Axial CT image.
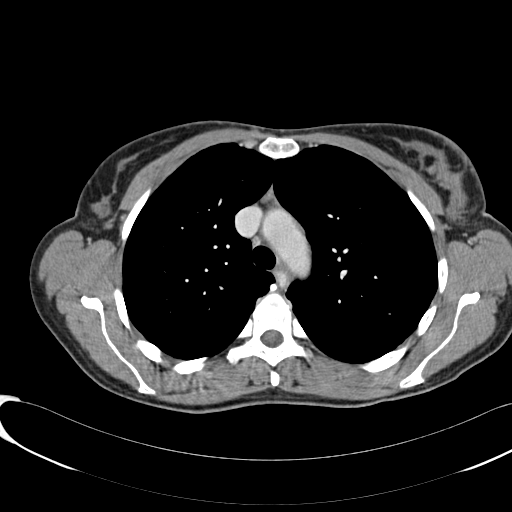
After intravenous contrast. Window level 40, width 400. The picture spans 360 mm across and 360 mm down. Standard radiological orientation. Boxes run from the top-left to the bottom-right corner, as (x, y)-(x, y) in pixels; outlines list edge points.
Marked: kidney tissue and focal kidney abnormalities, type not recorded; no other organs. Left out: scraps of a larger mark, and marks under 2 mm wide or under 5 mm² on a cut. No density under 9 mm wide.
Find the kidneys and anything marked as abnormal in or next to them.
The slice lies above the level of the kidneys, by roughly 17 cm; no kidney tissue is cut.